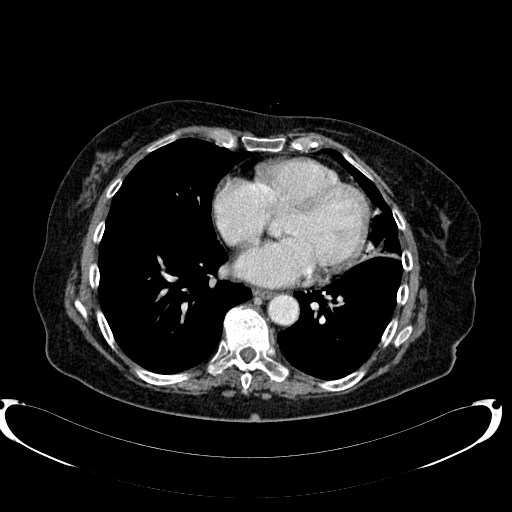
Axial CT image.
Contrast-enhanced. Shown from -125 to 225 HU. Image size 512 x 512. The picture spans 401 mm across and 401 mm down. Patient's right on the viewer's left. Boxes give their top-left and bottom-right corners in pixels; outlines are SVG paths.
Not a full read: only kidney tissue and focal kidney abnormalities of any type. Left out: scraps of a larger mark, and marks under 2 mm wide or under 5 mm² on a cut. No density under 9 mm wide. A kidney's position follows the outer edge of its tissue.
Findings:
No kidney is on this slice, which lies about 9 cm above the level of the kidneys.